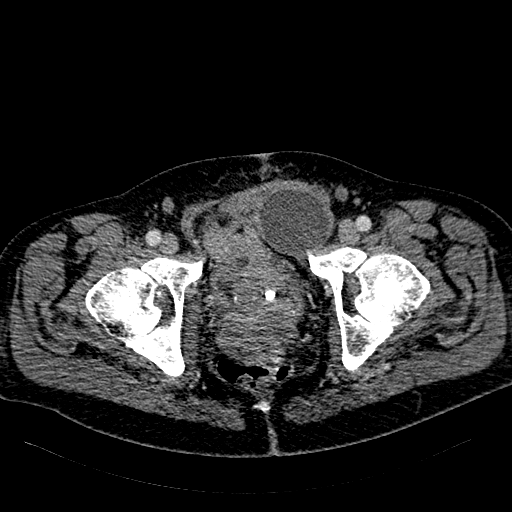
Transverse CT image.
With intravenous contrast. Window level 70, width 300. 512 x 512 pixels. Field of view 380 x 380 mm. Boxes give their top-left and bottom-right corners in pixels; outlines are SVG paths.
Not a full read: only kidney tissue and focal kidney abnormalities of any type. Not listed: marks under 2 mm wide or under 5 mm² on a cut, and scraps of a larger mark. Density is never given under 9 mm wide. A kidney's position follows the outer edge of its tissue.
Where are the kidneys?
This slice is roughly 17 cm below the level of the kidneys and shows no kidney.
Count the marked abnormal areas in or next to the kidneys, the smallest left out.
None.